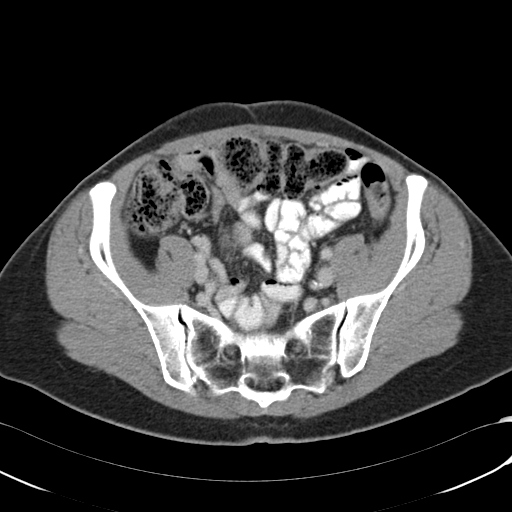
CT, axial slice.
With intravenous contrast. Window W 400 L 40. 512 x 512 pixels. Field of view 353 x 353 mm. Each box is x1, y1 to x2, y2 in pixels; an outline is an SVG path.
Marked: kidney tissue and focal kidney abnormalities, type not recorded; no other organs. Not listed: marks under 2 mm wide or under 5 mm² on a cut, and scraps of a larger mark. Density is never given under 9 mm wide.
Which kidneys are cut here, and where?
No kidney is on this slice, which lies about 8 cm below the level of the kidneys.
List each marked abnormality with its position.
None.